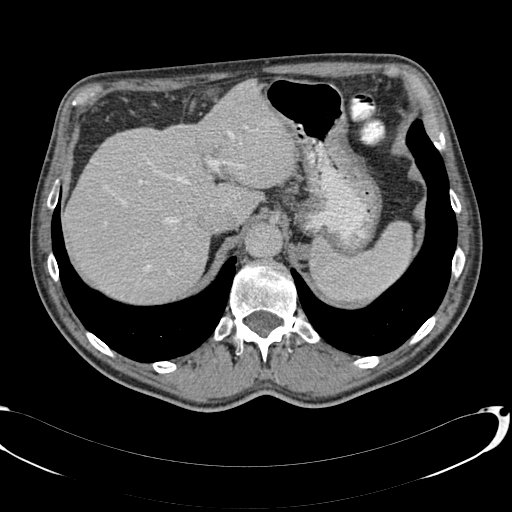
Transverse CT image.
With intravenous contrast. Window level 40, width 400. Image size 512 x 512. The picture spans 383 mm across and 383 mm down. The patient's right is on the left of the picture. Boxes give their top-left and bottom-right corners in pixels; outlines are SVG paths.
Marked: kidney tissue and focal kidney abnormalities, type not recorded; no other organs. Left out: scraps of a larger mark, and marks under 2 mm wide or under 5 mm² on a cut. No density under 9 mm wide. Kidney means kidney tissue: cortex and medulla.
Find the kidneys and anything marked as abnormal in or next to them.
This slice is less than 3 cm above the level of the kidneys and shows no kidney.